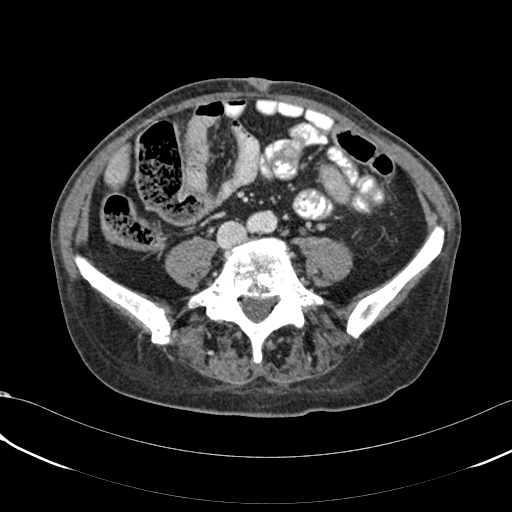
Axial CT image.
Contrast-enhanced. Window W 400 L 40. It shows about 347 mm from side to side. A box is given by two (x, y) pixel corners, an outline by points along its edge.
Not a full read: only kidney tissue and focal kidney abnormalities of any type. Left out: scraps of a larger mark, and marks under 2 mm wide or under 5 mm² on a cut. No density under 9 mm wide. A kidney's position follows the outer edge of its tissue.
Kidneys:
No kidney is on this slice, which lies less than 3 cm below the level of the kidneys.